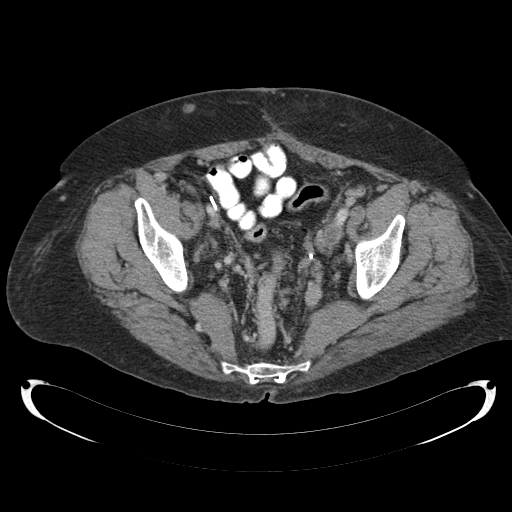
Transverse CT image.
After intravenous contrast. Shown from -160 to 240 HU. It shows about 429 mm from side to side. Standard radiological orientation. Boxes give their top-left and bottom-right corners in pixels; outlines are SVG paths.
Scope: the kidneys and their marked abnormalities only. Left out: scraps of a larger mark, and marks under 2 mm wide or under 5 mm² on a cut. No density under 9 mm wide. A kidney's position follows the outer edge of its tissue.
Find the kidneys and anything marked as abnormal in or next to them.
No kidney is on this slice, which lies roughly 12 cm below the level of the kidney.